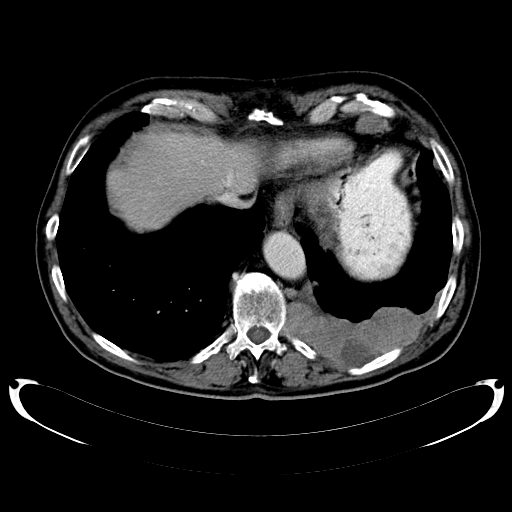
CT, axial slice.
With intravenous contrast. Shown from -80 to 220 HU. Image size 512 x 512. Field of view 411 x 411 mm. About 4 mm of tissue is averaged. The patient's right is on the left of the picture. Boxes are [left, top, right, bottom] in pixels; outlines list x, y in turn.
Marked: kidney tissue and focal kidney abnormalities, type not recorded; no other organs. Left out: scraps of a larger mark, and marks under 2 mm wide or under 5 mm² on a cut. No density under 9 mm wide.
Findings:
The slice lies above the level of the kidneys, by about 4 cm; no kidney tissue is cut.